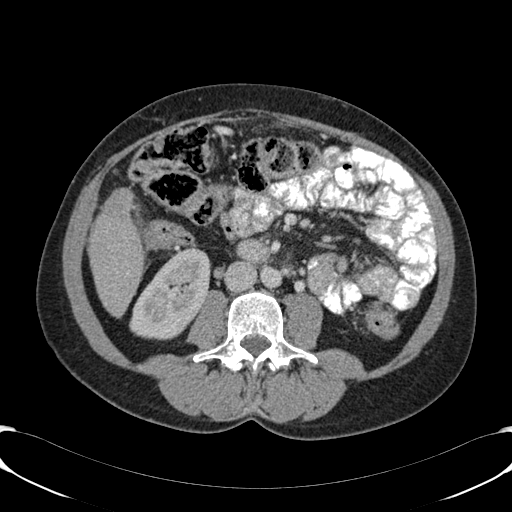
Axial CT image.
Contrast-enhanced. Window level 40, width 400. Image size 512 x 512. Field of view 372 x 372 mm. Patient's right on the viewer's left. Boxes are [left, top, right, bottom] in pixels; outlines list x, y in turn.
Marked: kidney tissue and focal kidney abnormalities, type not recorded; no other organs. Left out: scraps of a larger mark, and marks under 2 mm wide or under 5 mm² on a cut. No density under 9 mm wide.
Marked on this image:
Right kidney [128, 246, 212, 342], at the level of its lower pole. The left kidney is not seen on this cut.
No focal lesion is recorded in the right kidney on this cut.